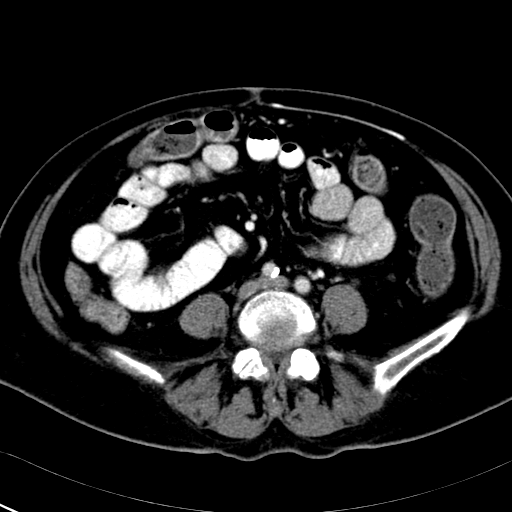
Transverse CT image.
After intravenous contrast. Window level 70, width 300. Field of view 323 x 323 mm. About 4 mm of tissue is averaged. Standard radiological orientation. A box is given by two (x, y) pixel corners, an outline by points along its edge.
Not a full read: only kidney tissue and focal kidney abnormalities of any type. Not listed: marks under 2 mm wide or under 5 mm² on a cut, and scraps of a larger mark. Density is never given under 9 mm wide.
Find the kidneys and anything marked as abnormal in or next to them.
The slice lies below the level of the kidneys, by roughly 3 cm; no kidney tissue is cut.